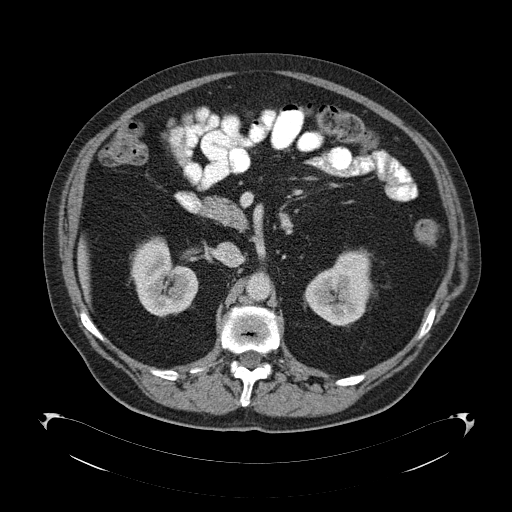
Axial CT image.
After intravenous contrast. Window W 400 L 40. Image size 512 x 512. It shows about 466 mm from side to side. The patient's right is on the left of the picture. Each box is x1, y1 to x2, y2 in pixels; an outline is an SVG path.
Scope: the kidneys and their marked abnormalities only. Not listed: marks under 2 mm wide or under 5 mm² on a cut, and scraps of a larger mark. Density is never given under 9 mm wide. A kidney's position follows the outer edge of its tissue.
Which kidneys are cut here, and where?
Right kidney x1=130 y1=235 x2=200 y2=318. The left renal parenchyma is at x1=303 y1=251 x2=373 y2=328.
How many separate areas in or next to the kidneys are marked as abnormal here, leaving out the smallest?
None.
No focal abnormality is marked in either kidney on this image.